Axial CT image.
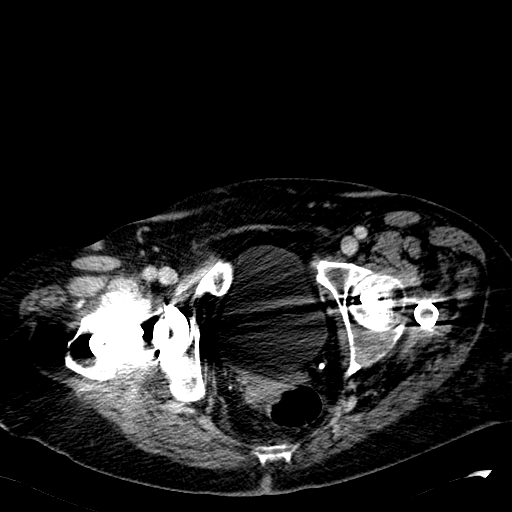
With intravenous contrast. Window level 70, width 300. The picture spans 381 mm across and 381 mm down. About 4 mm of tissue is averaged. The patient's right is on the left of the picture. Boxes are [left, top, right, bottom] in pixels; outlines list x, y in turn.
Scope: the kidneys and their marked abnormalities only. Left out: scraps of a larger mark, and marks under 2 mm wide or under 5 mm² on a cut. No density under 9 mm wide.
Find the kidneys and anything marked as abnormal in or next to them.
The slice lies below the level of the kidneys, by roughly 14 cm; no kidney tissue is cut.